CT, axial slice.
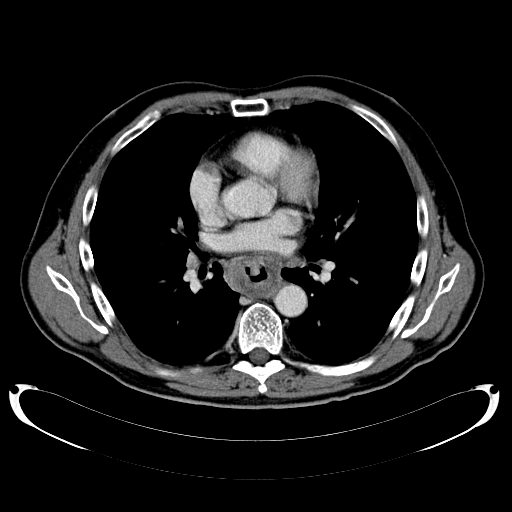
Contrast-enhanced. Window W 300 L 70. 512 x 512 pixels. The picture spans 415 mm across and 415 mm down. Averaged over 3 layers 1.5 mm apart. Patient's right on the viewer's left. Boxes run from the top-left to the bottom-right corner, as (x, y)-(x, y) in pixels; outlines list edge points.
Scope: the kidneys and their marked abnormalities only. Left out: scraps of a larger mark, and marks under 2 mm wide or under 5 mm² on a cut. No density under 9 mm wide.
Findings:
This slice is about 12 cm above the level of the kidneys and shows no kidney.